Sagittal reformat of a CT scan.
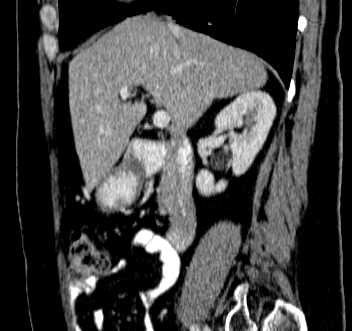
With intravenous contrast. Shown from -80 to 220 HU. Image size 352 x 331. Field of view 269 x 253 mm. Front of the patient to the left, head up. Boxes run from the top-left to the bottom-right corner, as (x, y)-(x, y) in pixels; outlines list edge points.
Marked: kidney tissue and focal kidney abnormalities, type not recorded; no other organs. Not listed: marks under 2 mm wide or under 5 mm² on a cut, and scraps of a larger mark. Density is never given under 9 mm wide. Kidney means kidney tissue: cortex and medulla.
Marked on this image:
Right kidney tissue: in two parts, outline (204, 170) (209, 171) (212, 174) (213, 181) (217, 185) (223, 180) (226, 183) (225, 188) (219, 192) (215, 192) (208, 196) (199, 192) (198, 190) (198, 176) and outline (252, 90) (261, 90) (264, 94) (267, 94) (272, 98) (275, 104) (275, 118) (271, 126) (271, 129) (268, 133) (267, 139) (264, 142) (262, 148) (256, 154) (253, 162) (250, 164) (247, 170) (239, 176) (236, 176) (233, 167) (232, 154) (229, 149) (230, 140) (226, 137) (227, 135) (225, 133) (216, 131) (215, 118) (226, 106) (235, 100) (238, 96) (242, 94) (248, 94).
No focal abnormality is marked in the right kidney on this image.